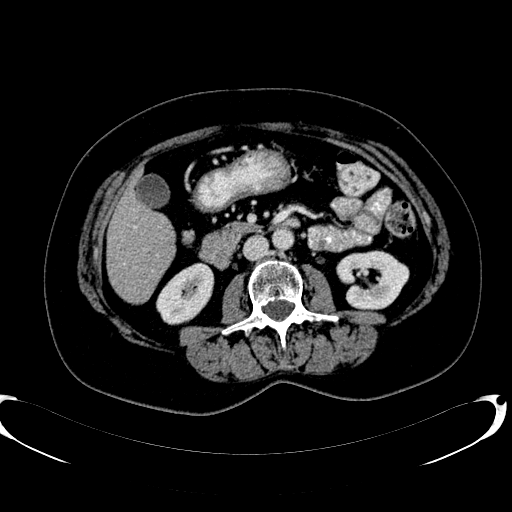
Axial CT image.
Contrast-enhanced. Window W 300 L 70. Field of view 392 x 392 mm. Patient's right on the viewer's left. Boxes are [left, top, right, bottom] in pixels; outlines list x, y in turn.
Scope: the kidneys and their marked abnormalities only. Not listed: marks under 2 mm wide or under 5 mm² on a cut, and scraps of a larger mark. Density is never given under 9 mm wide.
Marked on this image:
Right kidney [155, 261, 216, 327], at the level of its lower pole. Left kidney [335, 249, 411, 313].
No focal abnormality is marked in either kidney on this image.